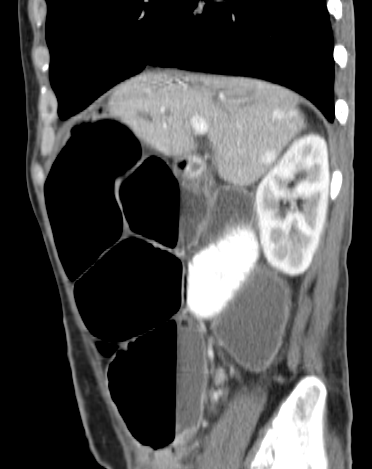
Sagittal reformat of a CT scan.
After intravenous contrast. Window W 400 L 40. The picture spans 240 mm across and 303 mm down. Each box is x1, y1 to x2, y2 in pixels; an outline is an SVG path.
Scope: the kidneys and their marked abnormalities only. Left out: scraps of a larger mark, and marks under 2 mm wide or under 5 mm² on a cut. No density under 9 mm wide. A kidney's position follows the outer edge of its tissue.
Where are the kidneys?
Right kidney tissue: x1=254 y1=133 x2=332 y2=278.
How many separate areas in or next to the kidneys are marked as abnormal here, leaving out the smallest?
None.
No focal abnormality is recorded in the right kidney on this cut.